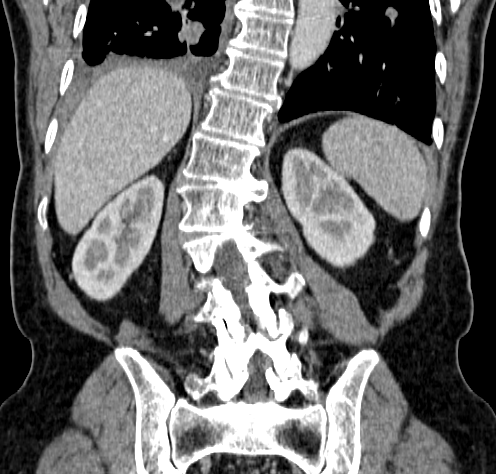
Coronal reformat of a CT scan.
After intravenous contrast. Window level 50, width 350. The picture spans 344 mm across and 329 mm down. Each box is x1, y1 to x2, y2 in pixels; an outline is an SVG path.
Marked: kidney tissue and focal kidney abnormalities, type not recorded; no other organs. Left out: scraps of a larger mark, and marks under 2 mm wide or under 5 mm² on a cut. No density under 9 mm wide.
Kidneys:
Right kidney x1=70 y1=173 x2=166 y2=303. The left renal parenchyma is at x1=280 y1=145 x2=377 y2=268.
No focal abnormality is recorded in either kidney on this cut.